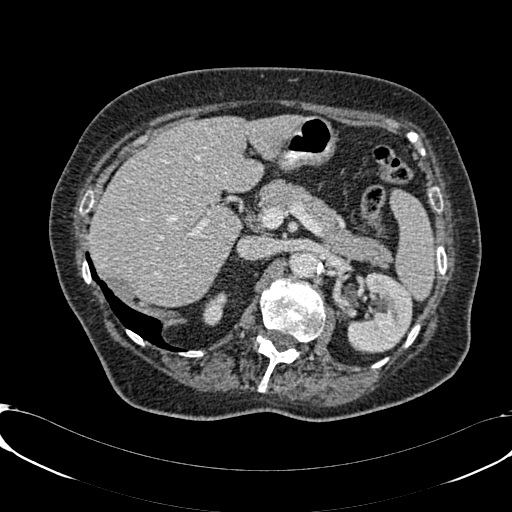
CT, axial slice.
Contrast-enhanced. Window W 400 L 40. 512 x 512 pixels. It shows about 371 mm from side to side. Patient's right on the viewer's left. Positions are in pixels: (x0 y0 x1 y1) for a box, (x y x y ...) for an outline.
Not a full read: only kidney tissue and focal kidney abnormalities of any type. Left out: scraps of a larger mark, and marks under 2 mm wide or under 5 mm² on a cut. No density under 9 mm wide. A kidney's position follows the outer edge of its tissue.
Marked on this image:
Right kidney tissue: outline (220 292 225 292 228 297 228 304 224 309 223 313 223 320 221 323 216 326 207 326 202 322 202 314 204 308 206 304), cut through its upper third. Left kidney tissue: outline (371 273 386 275 399 282 407 290 412 299 412 322 407 333 391 349 381 353 361 353 356 351 350 343 348 337 349 325 354 322 371 322 374 319 374 315 377 312 385 312 389 308 389 302 387 300 372 300 369 297 370 291 367 288 366 279 367 276), at the level of its middle third.
No focal lesion is recorded in either kidney on this cut.